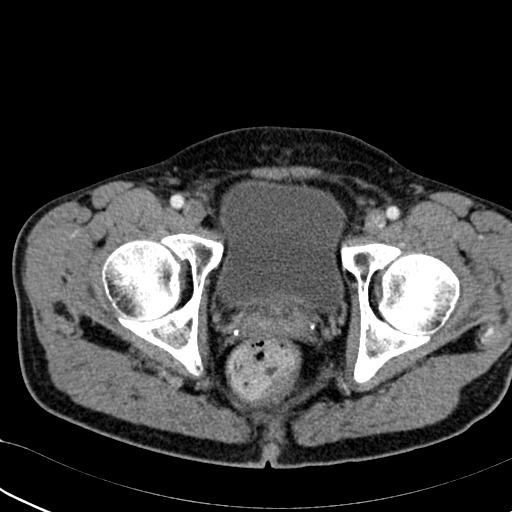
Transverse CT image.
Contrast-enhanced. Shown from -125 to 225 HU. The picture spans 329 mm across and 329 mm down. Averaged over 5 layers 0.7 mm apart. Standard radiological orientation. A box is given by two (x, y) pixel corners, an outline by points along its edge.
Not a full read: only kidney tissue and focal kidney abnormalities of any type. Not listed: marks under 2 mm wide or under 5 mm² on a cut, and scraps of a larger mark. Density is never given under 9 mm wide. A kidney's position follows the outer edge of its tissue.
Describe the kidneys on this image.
This slice is about 18 cm below the level of the kidney and shows no kidney.